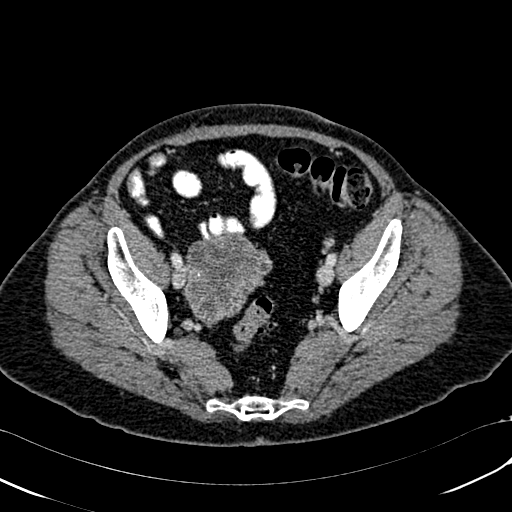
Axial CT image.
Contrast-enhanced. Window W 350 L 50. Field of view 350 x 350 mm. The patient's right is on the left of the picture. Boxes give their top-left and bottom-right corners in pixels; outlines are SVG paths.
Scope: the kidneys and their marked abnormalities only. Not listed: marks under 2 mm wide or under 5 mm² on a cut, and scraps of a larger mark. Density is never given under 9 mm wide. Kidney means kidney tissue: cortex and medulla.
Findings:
No kidney is on this slice, which lies roughly 10 cm below the level of the kidneys.